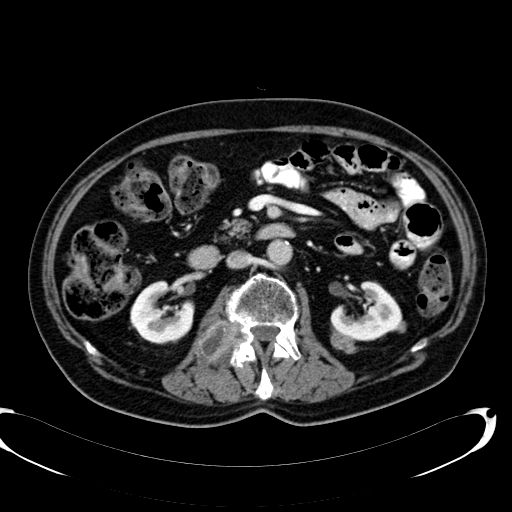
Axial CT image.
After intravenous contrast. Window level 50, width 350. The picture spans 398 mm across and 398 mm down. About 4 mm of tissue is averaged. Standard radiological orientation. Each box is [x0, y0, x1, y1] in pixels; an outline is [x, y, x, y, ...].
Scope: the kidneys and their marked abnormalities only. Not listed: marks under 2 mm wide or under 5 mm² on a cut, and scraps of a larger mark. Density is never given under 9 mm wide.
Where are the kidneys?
The right renal parenchyma is at [129, 280, 197, 346], cut through its interpolar region. Left kidney tissue: outline [365, 281, 372, 281, 379, 284, 394, 297, 401, 310, 402, 321, 397, 328, 379, 338, 370, 341, 357, 341, 338, 331, 332, 325, 331, 314, 341, 305, 344, 311, 349, 316, 352, 316, 352, 318, 355, 321, 356, 321, 359, 317, 360, 318, 361, 316, 365, 315, 368, 311, 368, 308, 375, 304, 372, 298, 361, 289, 361, 284].
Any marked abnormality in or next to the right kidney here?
No. No focal abnormality is recorded in the right kidney on this cut.
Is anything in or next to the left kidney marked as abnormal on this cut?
Yes. The left kidney has a focal abnormality of 24 x 15 mm, posteromedial part, outline [335, 328, 339, 332, 351, 337, 354, 343, 353, 344, 355, 347, 355, 351, 353, 353, 349, 354, 346, 353, 343, 349, 338, 349, 331, 345, 331, 339, 332, 338, 331, 332, 332, 329]; attenuation near 60 HU, darker than the nearby kidney tissue (about 185 HU). 10 x 8 mm focal abnormality of the left kidney, lateral part, at [396, 320, 408, 334].